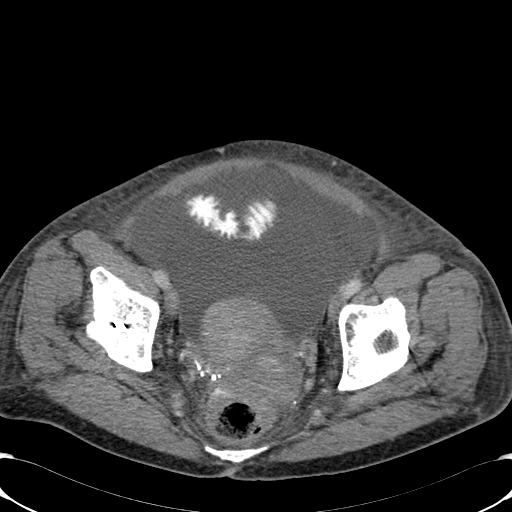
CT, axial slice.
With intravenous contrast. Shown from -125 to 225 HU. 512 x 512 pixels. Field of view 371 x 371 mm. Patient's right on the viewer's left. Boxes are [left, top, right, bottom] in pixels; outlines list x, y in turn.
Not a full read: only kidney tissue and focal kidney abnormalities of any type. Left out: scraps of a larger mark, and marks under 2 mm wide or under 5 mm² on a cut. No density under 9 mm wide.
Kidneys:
No kidney is on this slice, which lies roughly 12 cm below the level of the kidneys.